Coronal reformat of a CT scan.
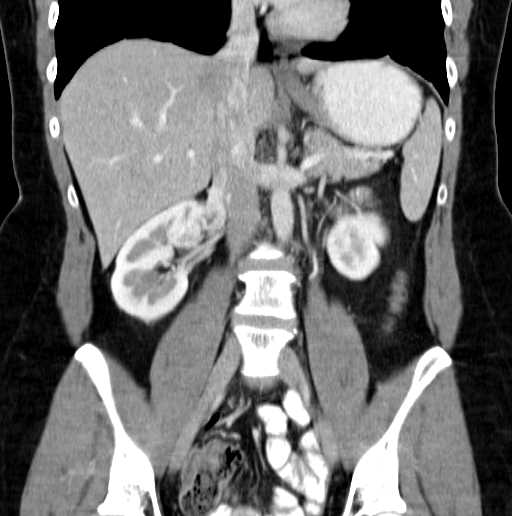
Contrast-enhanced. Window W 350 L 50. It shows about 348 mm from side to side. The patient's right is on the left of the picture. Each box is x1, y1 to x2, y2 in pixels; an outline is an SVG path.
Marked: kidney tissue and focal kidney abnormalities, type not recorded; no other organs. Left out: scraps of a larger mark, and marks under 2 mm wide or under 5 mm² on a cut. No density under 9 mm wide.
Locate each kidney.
Right kidney tissue: outline M189 199H195L201 203L206 204L208 216L207 218H201L198 221L200 225L199 235L191 238H183L176 243L166 244L171 247L170 262L168 266L158 268V272L163 279L165 278L176 267H180L186 273L189 281L184 297L172 311L159 319L151 321L142 320L120 309L111 291V278L115 271L116 261L120 248L136 230L139 229L152 217L174 205H177Z. Left kidney tissue: outline M352 216L376 217V221L385 233V242L378 246L380 255L377 267L362 279L350 278L336 269L330 258L326 243L327 234L344 219Z.
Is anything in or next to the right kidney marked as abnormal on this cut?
No. No focal abnormality is marked in the right kidney on this image.
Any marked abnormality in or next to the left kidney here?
No. The left kidney shows no marked lesion here.